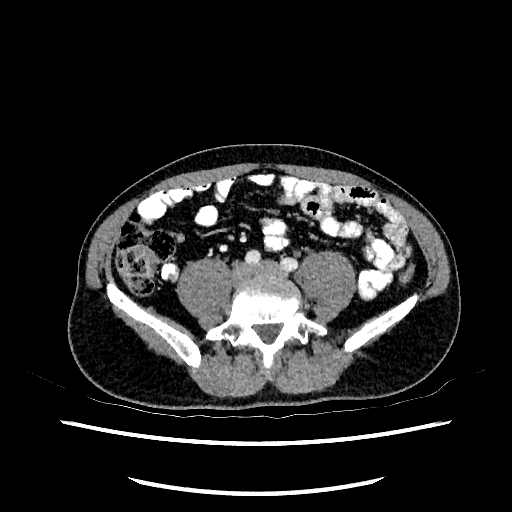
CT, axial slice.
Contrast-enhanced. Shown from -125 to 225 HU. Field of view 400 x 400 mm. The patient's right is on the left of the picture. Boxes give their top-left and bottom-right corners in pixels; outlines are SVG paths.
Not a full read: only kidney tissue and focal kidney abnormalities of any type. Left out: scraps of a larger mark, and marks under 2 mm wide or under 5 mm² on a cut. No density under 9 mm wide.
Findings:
No kidney is on this slice, which lies roughly 5 cm below the level of the kidneys.